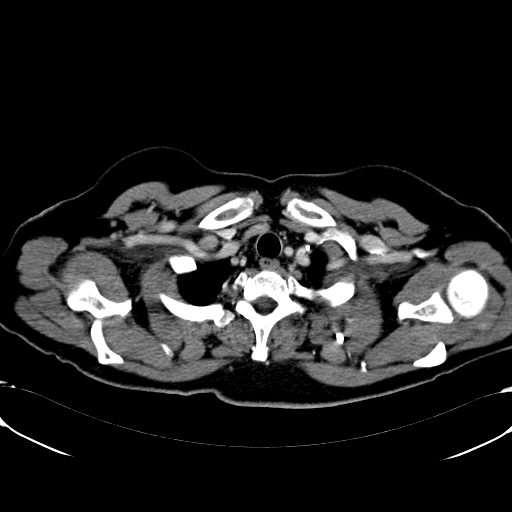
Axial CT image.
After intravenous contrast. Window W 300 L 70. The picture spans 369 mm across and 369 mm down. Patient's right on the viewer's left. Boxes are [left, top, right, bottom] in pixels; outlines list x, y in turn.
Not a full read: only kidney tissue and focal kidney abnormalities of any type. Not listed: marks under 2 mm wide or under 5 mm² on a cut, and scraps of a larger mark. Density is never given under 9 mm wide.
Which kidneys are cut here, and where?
The slice lies above the level of the kidneys, by about 23 cm; no kidney tissue is cut.
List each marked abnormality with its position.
None.